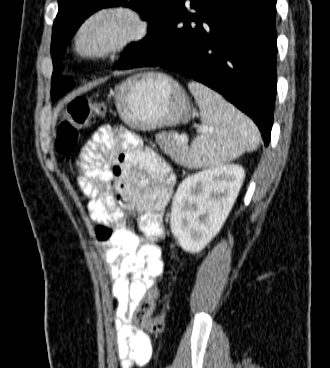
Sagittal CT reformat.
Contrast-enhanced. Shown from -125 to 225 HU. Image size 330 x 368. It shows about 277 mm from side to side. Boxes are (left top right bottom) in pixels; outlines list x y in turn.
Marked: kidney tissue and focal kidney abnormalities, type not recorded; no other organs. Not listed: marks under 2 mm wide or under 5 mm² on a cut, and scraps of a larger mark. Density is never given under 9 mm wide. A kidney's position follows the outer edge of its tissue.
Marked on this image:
Left kidney (167 162 247 256).
No focal abnormality is marked in the left kidney on this image.